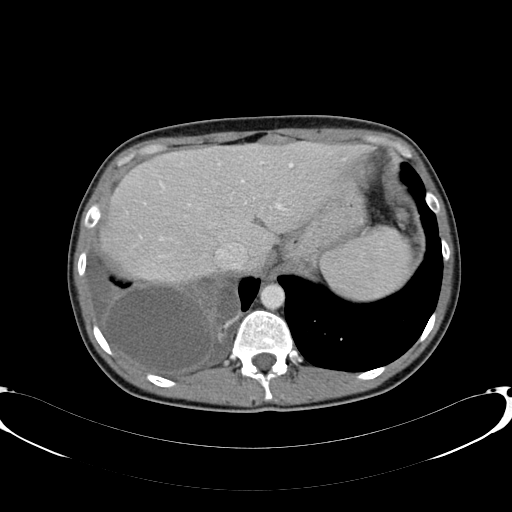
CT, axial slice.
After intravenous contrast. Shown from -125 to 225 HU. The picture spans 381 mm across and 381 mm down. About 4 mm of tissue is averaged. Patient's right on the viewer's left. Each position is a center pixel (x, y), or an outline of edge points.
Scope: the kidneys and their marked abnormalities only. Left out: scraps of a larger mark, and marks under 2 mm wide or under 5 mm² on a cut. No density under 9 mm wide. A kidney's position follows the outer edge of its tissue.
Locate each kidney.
The slice lies above the level of the kidneys, by less than 3 cm; no kidney tissue is cut.
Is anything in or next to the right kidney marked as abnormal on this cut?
No.
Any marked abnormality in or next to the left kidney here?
No.